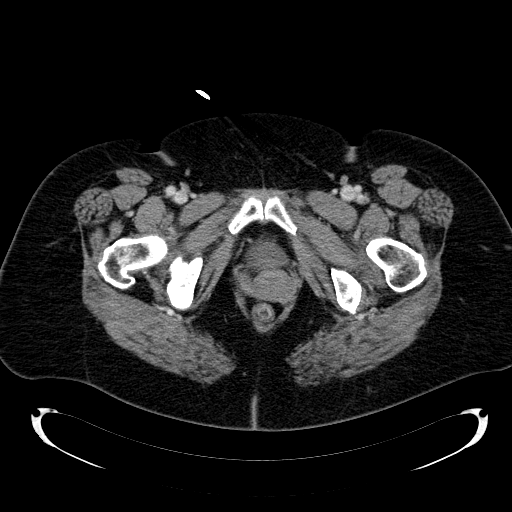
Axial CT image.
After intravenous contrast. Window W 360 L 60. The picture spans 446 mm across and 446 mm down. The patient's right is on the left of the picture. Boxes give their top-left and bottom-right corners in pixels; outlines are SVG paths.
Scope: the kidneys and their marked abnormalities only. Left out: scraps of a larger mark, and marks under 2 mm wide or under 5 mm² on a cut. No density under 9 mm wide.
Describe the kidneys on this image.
This slice is roughly 18 cm below the level of the kidneys and shows no kidney.